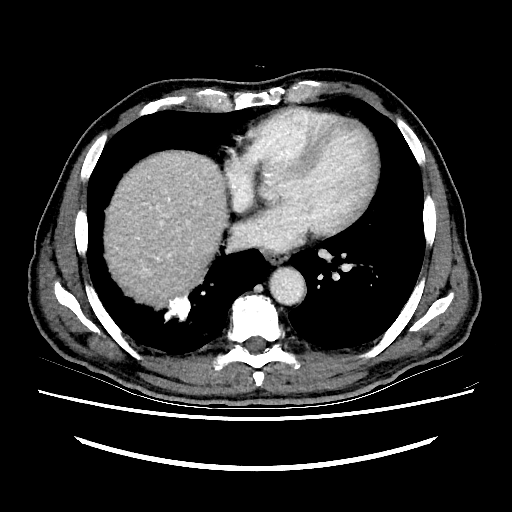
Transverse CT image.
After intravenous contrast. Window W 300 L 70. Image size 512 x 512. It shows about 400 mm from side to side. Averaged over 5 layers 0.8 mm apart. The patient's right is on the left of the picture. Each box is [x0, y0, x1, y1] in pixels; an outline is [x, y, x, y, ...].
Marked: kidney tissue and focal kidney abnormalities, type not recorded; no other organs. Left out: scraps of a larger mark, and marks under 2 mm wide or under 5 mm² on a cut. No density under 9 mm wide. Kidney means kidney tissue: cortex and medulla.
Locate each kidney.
This slice is about 8 cm above the level of the kidneys and shows no kidney.
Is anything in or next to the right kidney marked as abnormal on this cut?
No.
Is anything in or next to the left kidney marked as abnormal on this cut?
No.